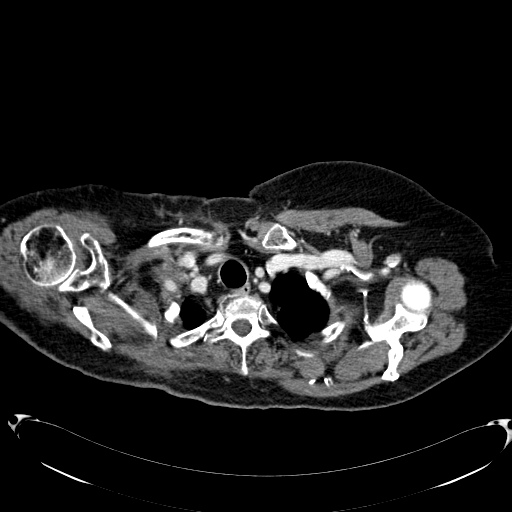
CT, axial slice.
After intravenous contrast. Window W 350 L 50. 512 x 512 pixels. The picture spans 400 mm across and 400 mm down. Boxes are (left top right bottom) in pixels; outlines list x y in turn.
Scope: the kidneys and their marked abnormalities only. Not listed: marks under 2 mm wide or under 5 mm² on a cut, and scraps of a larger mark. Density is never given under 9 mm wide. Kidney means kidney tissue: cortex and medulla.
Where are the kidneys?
This slice is roughly 24 cm above the level of the kidneys and shows no kidney.
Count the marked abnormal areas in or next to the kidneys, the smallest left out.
None.